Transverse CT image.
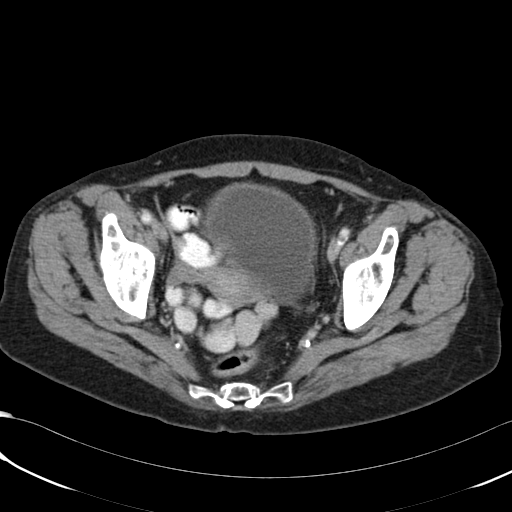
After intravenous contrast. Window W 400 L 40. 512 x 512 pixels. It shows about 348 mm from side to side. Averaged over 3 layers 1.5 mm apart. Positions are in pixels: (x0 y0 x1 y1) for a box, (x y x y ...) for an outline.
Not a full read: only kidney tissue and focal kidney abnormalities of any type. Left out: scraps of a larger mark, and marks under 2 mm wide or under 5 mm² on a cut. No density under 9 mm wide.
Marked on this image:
This slice is roughly 12 cm below the level of the kidneys and shows no kidney.